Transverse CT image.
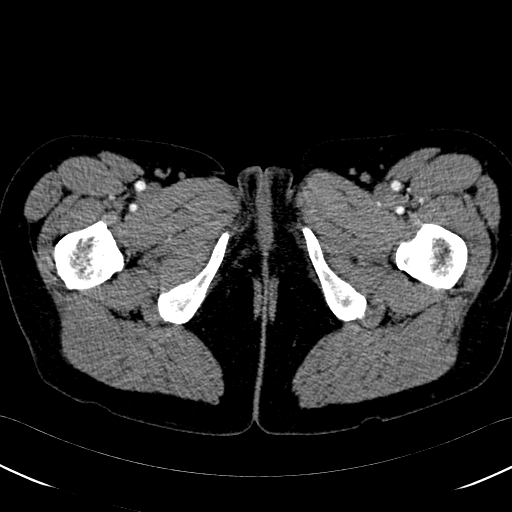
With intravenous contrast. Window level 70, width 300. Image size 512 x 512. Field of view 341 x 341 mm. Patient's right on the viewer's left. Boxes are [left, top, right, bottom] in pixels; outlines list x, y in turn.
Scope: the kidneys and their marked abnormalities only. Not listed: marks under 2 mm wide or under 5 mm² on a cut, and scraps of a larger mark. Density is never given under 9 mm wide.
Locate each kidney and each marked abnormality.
No kidney is on this slice, which lies about 24 cm below the level of the kidneys.